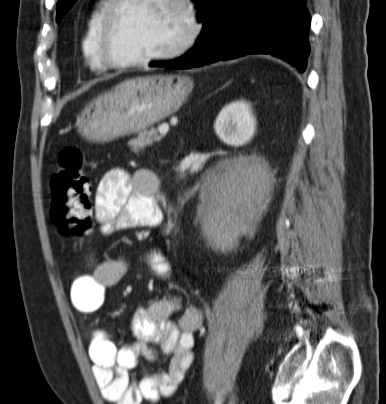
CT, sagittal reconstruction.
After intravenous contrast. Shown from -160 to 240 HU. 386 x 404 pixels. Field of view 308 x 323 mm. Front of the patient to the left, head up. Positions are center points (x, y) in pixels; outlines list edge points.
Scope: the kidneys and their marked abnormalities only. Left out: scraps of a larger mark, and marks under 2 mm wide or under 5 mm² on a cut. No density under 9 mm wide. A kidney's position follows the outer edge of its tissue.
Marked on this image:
Left kidney tissue: outline (234, 101) (247, 102) (250, 105) (255, 118) (253, 137) (245, 145) (238, 147) (230, 146) (222, 141) (216, 133) (216, 119) (219, 112) (230, 102).
| Finding and side | Description | Size on this cut | Attenuation | Position |
|---|---|---|---|---|
| lesion, left kidney | separate from the kidney tissue on this cut, joined to it elsewhere | 80 x 58 mm | about 50 HU inside | outline (236, 156) (254, 156) (262, 161) (275, 177) (270, 186) (273, 196) (269, 202) (267, 210) (263, 212) (253, 232) (244, 234) (242, 238) (230, 250) (218, 250) (213, 246) (213, 241) (205, 234) (205, 232) (196, 221) (202, 198) (200, 196) (200, 183) (205, 179) (205, 177) (215, 166) (229, 158) |